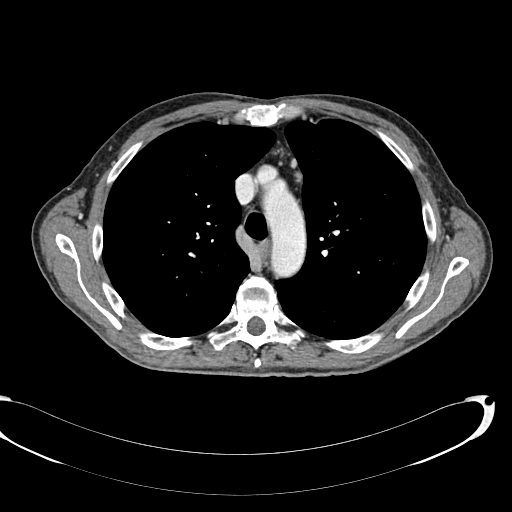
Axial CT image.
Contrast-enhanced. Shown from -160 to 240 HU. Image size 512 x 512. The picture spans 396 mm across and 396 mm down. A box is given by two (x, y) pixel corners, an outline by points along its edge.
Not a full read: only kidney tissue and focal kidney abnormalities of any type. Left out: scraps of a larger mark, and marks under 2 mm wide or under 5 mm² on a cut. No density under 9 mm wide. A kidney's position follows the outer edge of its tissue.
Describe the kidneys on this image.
This slice is about 18 cm above the level of the kidney and shows no kidney.